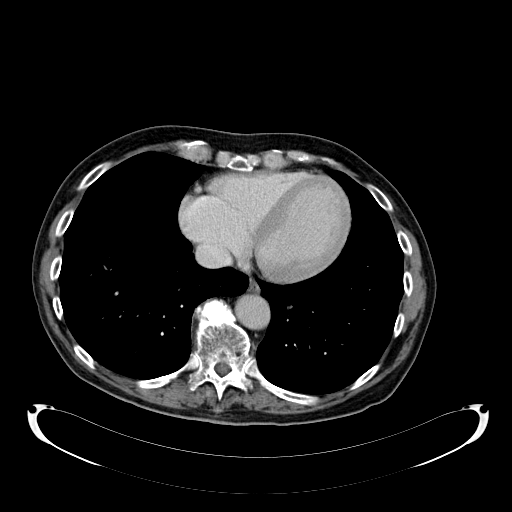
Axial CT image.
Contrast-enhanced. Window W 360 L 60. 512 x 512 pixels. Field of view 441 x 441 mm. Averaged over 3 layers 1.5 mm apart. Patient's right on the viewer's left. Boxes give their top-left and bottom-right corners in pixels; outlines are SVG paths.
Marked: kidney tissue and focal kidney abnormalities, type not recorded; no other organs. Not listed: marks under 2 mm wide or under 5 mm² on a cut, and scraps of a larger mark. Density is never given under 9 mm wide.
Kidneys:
No kidney is on this slice, which lies about 5 cm above the level of the kidneys.